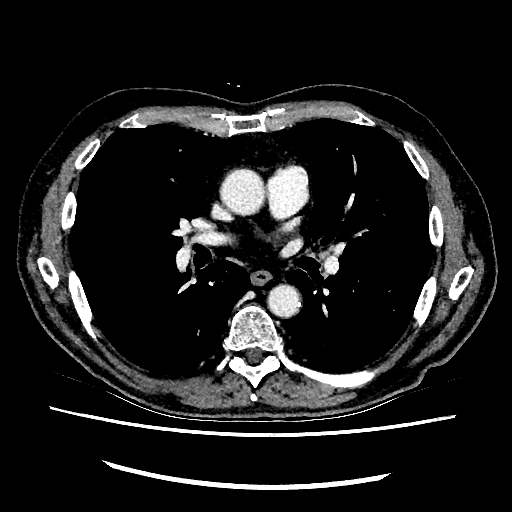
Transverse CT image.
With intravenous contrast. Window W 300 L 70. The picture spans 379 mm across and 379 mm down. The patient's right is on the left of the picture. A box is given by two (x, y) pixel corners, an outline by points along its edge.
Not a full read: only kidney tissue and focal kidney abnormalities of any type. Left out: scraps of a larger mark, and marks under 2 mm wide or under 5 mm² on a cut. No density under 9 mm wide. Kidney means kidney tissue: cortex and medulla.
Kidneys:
The slice lies above the level of the kidneys, by about 15 cm; no kidney tissue is cut.